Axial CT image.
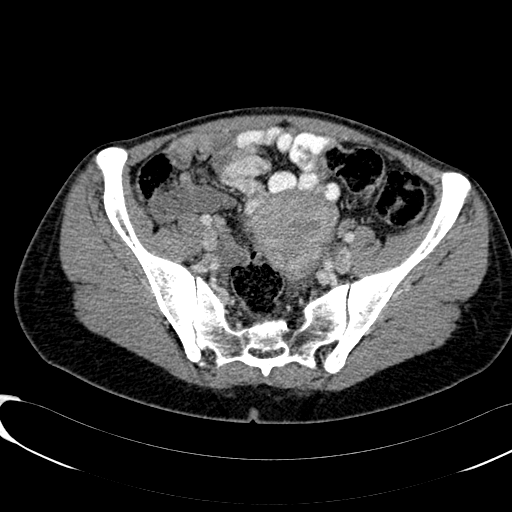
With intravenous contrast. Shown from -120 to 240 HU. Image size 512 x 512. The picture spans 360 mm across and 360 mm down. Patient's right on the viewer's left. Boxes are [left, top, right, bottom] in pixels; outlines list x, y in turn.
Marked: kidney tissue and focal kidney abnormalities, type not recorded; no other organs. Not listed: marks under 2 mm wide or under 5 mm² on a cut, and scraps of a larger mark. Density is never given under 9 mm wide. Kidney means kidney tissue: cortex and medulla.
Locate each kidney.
The slice lies below the level of the kidneys, by roughly 9 cm; no kidney tissue is cut.
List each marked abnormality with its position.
None.